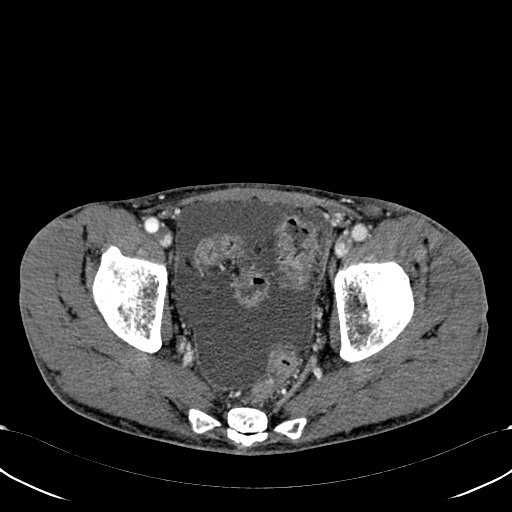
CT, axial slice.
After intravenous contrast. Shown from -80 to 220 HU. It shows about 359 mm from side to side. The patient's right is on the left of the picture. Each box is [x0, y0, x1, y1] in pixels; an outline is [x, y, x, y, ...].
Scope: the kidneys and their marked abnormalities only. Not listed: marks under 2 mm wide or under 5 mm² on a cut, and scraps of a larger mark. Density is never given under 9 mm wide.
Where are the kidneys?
No kidney is on this slice, which lies about 12 cm below the level of the kidney.
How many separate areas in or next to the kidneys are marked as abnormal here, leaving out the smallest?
None.